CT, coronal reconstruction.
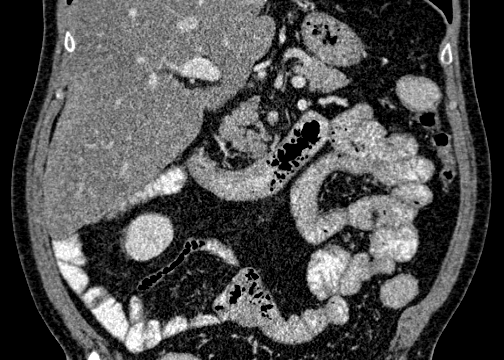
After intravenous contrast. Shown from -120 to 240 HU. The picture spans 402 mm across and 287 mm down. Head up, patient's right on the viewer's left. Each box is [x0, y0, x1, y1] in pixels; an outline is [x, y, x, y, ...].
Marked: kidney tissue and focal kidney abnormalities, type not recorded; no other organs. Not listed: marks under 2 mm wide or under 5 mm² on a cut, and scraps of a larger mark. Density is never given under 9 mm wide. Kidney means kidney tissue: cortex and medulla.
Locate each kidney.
Right kidney tissue: outline [143, 214, 158, 214, 167, 217, 170, 223, 172, 224, 173, 238, 169, 246, 158, 256, 147, 261, 138, 261, 128, 255, 125, 249, 125, 239, 127, 237, 127, 230, 130, 224, 140, 215]. The left kidney is not seen on this cut.
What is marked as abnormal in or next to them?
No focal abnormality is marked in the right kidney on this image.